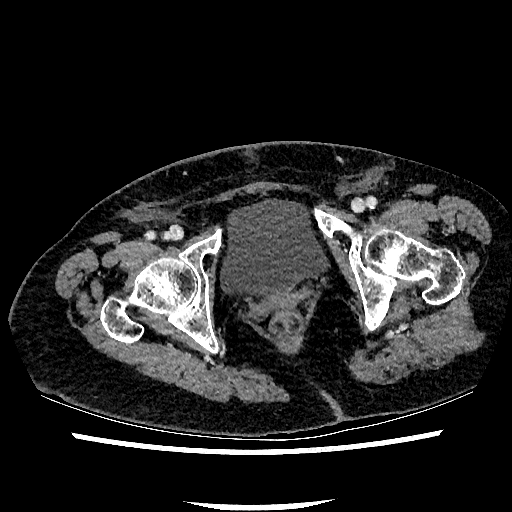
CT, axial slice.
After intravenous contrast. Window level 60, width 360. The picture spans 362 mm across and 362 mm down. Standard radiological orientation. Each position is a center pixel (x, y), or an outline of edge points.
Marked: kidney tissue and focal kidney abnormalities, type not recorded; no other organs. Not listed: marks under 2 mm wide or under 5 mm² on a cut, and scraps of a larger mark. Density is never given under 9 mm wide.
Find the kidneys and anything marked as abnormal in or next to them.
This slice is roughly 16 cm below the level of the kidneys and shows no kidney.